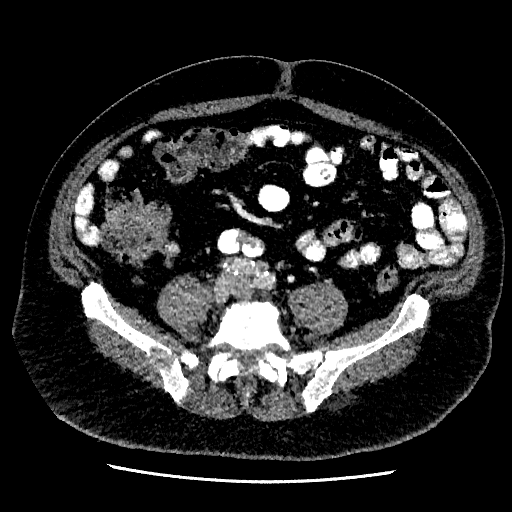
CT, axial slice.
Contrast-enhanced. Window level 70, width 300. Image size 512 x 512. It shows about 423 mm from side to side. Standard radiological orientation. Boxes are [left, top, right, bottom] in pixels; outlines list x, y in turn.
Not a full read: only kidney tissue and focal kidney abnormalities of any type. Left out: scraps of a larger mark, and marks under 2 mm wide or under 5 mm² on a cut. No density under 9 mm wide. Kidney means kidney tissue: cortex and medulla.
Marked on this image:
The slice lies below the level of the kidneys, by less than 3 cm; no kidney tissue is cut.